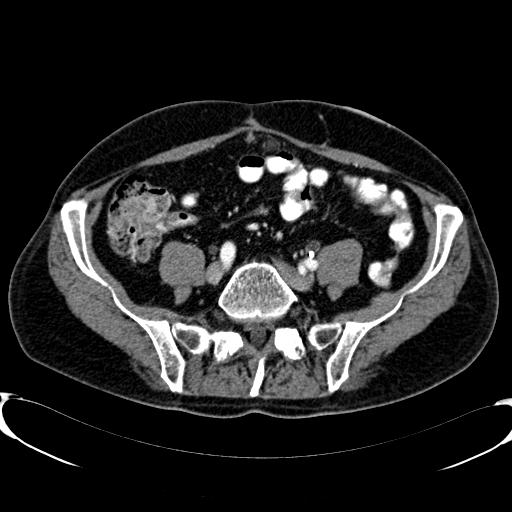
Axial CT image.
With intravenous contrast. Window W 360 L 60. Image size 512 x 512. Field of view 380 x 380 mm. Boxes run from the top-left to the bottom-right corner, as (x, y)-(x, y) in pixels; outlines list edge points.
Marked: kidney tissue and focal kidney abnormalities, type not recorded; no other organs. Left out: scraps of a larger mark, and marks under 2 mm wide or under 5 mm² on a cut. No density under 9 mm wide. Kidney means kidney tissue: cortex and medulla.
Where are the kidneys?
No kidney is on this slice, which lies about 8 cm below the level of the kidneys.
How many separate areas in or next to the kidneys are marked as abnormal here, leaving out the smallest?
None.